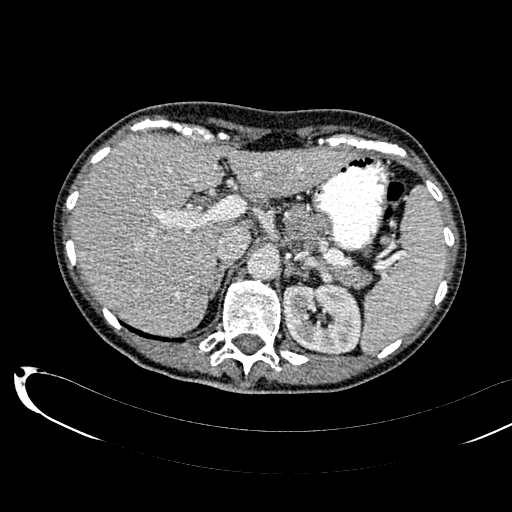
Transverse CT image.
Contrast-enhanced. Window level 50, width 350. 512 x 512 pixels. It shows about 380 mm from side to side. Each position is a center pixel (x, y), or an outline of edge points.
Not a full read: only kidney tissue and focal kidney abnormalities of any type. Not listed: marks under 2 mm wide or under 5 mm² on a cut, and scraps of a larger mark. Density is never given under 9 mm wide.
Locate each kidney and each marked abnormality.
The right kidney is not seen on this cut. Left kidney tissue: outline (292, 286) (305, 286) (313, 288) (314, 290) (316, 290) (318, 287) (321, 286) (337, 286) (344, 288) (348, 291) (356, 300) (358, 312) (360, 313) (361, 331) (360, 337) (358, 338) (358, 344) (350, 352) (346, 353) (322, 353) (303, 348) (301, 345) (299, 345) (294, 340) (294, 338) (289, 332) (289, 329) (286, 326) (283, 307) (284, 291) (286, 290) (286, 288).
No focal lesion is recorded in the left kidney on this cut.